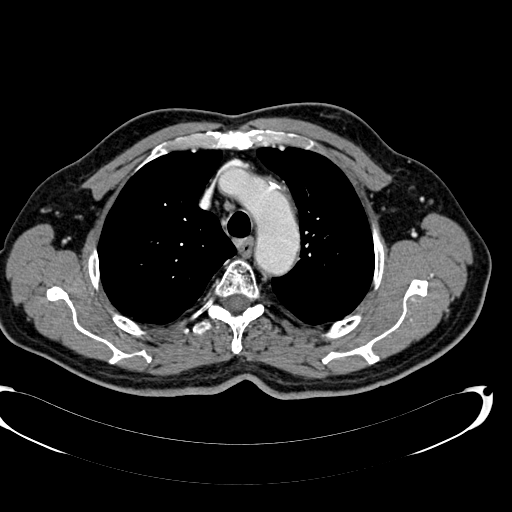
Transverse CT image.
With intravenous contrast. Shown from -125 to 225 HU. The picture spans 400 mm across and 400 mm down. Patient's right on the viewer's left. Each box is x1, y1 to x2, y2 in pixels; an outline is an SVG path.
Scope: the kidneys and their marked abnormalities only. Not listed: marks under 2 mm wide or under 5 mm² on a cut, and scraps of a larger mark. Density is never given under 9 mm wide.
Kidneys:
The slice lies above the level of the kidney, by roughly 23 cm; no kidney tissue is cut.